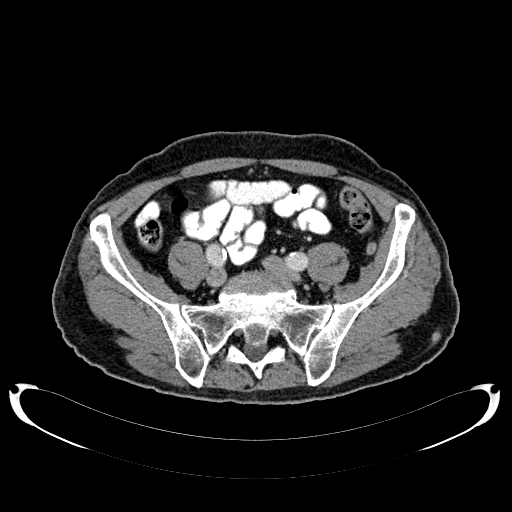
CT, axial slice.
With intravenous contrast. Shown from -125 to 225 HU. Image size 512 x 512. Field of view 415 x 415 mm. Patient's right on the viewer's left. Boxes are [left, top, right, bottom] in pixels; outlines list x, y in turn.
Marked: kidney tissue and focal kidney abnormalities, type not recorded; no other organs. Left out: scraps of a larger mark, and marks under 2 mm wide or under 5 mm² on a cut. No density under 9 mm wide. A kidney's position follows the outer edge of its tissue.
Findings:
The slice lies below the level of the kidneys, by about 8 cm; no kidney tissue is cut.